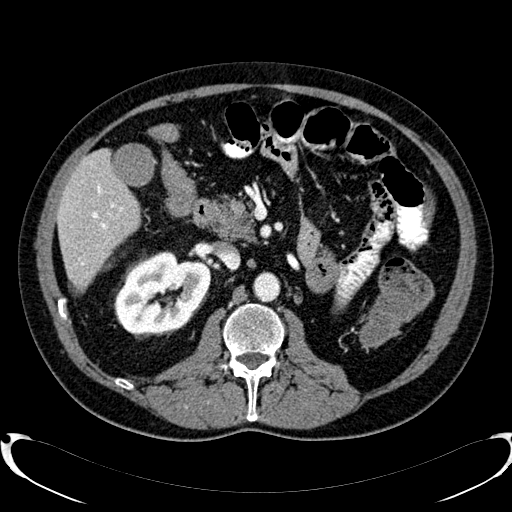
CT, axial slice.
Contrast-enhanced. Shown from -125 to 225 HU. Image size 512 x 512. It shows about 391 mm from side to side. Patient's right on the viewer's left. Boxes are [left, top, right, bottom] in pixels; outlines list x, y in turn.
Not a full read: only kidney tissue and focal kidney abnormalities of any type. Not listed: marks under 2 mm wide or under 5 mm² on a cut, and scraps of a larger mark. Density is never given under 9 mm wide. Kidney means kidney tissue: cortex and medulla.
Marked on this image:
The right renal parenchyma is at [115, 252, 213, 336]. There is no left kidney.
No abnormality is recorded in the right kidney on this cut.